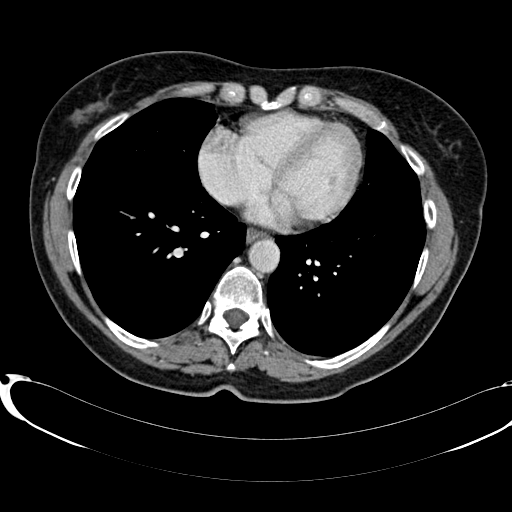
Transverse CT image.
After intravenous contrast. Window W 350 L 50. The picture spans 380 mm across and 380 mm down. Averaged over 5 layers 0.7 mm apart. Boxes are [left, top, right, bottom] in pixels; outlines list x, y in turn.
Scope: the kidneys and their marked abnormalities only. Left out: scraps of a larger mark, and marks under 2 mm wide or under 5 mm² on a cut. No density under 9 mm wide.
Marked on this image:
The slice lies above the level of the kidneys, by about 11 cm; no kidney tissue is cut.